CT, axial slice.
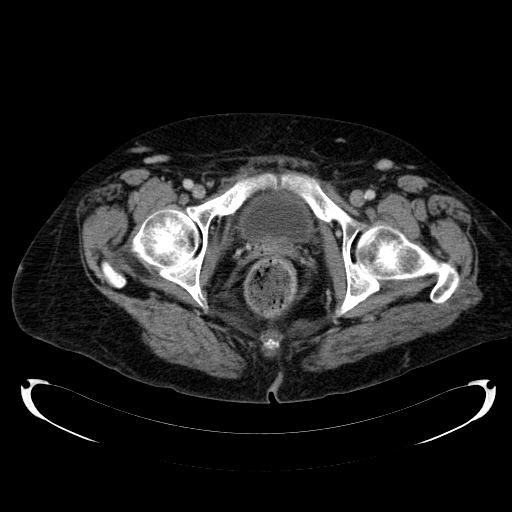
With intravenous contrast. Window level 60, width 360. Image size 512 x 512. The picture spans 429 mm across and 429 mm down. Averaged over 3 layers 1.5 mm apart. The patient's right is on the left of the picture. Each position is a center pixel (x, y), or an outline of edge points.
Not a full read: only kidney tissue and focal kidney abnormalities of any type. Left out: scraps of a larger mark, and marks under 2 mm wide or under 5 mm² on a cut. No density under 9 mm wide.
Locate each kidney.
This slice is roughly 17 cm below the level of the kidney and shows no kidney.
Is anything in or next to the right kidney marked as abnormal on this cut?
No.
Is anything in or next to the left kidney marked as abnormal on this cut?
No.